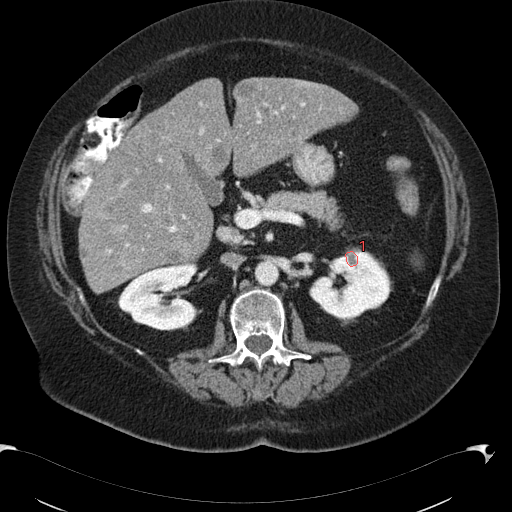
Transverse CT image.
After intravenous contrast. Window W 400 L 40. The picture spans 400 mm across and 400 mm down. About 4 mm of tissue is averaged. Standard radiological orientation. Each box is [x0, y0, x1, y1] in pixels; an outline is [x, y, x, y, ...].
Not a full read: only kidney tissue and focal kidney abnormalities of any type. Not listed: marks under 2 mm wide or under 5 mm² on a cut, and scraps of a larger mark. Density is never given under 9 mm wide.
Right kidney tissue: [117, 263, 199, 332], at the level of its mid portion. Left kidney tissue: outline [349, 250, 365, 251, 374, 257, 383, 266, 389, 279, 389, 296, 387, 300, 384, 303, 382, 303, 379, 307, 363, 312, 360, 316, 354, 317, 353, 319, 339, 319, 338, 317, 335, 317, 326, 312, 311, 297, 310, 289, 312, 284, 321, 276, 328, 276, 330, 278, 330, 281, 332, 282, 332, 287, 334, 289, 337, 289, 339, 292, 341, 292, 343, 289, 345, 289, 349, 284, 346, 275, 335, 274, 330, 268, 330, 265, 332, 264, 333, 260, 337, 257, 344, 255, 347, 255, 348, 261, 351, 265, 355, 264, 356, 257, 352, 253, 347, 254], at the level of its mid portion.
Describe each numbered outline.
1. The left kidney has a focal lesion of 10 x 8 mm, anterior part.